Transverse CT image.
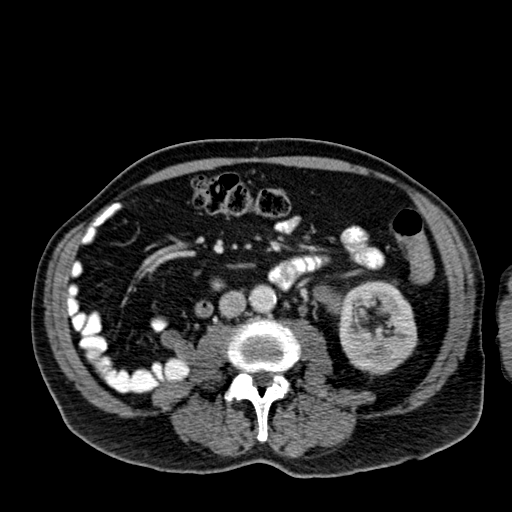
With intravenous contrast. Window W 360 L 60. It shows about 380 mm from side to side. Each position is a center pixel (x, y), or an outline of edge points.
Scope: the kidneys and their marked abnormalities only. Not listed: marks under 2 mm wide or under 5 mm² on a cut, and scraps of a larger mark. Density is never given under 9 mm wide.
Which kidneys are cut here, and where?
The right kidney is not seen on this cut. Left kidney tissue: outline (375, 282) (391, 284) (399, 290) (411, 307) (412, 312) (414, 314) (416, 328) (418, 331) (418, 341) (410, 356) (401, 365) (386, 374) (372, 374) (361, 370) (353, 365) (346, 356) (340, 340) (341, 319) (344, 313) (348, 293) (362, 284).
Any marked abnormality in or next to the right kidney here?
No.
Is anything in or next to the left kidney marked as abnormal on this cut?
No. No focal lesion is recorded in the left kidney on this cut.